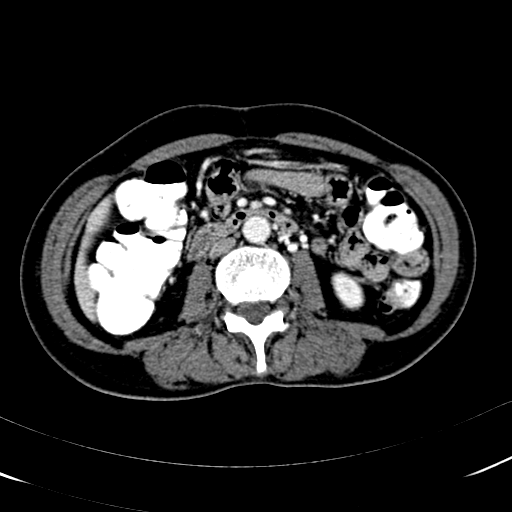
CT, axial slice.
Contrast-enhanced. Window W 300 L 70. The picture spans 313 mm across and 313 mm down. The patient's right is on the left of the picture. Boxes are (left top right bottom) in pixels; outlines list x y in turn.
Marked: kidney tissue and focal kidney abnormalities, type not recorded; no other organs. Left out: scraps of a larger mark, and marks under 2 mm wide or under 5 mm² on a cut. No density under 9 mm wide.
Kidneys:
The right kidney ends at about this level. The left renal parenchyma is at (332 271 365 310), at the level of its lower pole.
No focal abnormality is marked in the left kidney on this image.